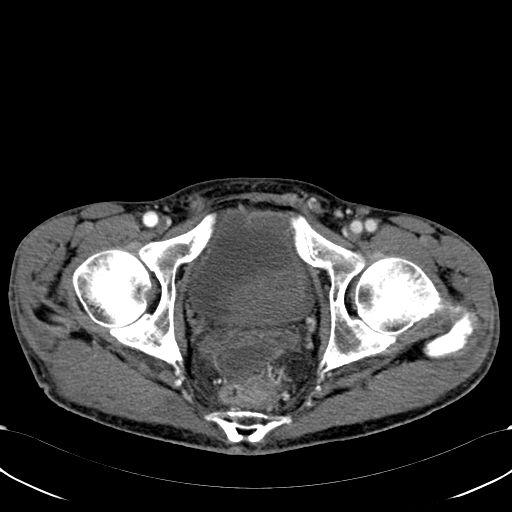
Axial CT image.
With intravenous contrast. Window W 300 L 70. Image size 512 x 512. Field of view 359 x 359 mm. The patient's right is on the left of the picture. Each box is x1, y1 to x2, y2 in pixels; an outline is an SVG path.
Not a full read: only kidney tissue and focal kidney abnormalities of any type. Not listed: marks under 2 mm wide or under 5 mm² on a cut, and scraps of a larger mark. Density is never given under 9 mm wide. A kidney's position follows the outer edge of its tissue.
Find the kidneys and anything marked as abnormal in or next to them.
No kidney is on this slice, which lies roughly 15 cm below the level of the kidney.